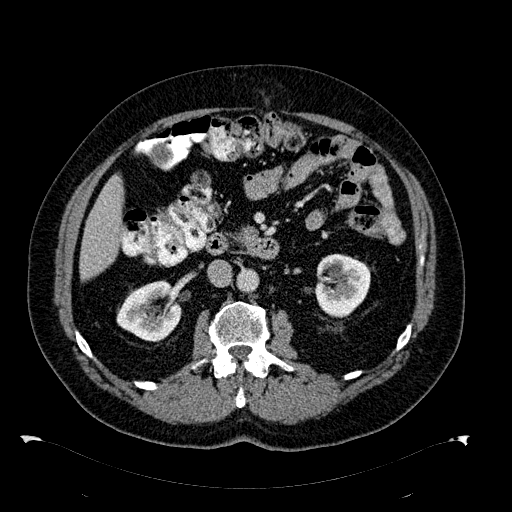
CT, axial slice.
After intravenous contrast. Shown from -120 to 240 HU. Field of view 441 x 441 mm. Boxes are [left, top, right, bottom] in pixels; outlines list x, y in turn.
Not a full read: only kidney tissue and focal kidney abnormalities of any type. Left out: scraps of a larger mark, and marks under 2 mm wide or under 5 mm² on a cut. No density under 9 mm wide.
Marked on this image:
Right kidney tissue: outline [154, 282, 167, 282, 170, 284, 171, 289, 176, 294, 174, 303, 178, 304, 181, 309, 179, 322, 174, 329, 165, 338, 156, 341, 144, 340, 136, 336, 134, 333, 123, 329, 117, 322, 118, 311, 122, 307, 125, 300, 134, 291, 146, 286, 147, 284]. Left kidney tissue: outline [331, 254, 347, 255, 348, 257, 351, 257, 362, 262, 366, 265, 370, 274, 370, 285, 365, 298, 358, 307, 351, 313, 341, 317, 332, 316, 323, 310, 320, 307, 316, 295, 316, 288, 319, 281, 317, 277, 319, 262, 327, 255]; the slice crosses its lower third.
1.1 x 1.0 cm lesion of the left kidney, anterior part, at [329, 262, 343, 277]; average density 10 HU, near water density.
The right kidney shows no marked lesion here.